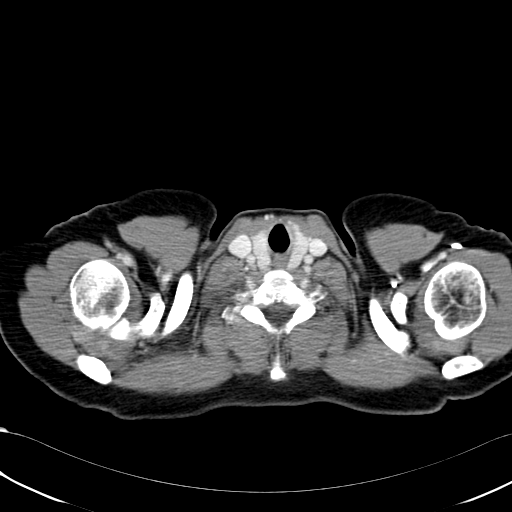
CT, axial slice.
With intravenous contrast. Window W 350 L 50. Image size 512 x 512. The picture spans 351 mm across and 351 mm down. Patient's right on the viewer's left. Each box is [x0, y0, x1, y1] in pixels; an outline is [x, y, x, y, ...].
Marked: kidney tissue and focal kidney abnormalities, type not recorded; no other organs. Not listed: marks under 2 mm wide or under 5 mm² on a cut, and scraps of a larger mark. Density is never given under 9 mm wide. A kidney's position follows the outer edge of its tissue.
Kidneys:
This slice is about 24 cm above the level of the kidneys and shows no kidney.